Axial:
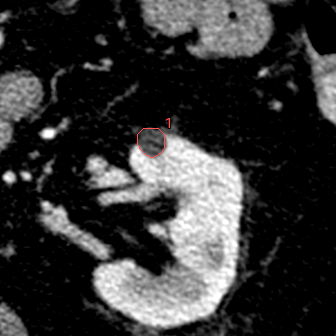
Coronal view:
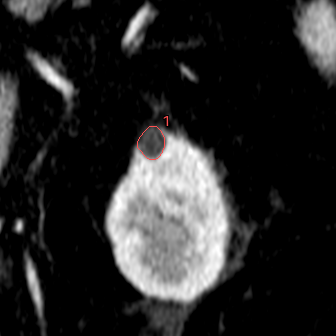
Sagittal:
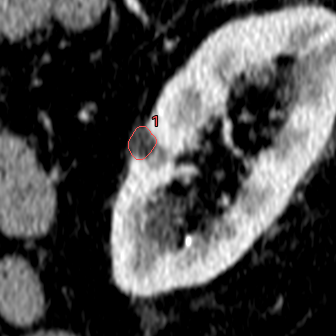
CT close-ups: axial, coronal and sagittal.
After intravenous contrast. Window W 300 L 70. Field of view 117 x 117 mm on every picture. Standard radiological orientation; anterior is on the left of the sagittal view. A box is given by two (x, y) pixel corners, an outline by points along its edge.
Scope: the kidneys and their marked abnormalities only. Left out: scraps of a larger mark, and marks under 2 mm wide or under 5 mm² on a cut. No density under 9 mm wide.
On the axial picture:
Left kidney tissue: outline (162, 130) (170, 130) (178, 136) (188, 141) (192, 141) (207, 152) (212, 152) (218, 156) (224, 157) (239, 172) (242, 178) (244, 201) (242, 203) (242, 218) (240, 221) (240, 257) (235, 266) (233, 286) (228, 295) (224, 297) (215, 309) (203, 318) (197, 318) (180, 325) (150, 327) (148, 325) (142, 325) (126, 314) (114, 309) (99, 294) (98, 288) (94, 284) (94, 274) (101, 262) (106, 262) (108, 260) (121, 260) (127, 258) (129, 260) (134, 260) (151, 271) (159, 271) (169, 266) (174, 261) (177, 253) (177, 246) (172, 236) (172, 229) (179, 218) (181, 211) (188, 202) (188, 196) (180, 188) (175, 188) (173, 186) (160, 186) (156, 188) (145, 183) (132, 170) (132, 165) (130, 163) (130, 152) (136, 142) (141, 148) (151, 156) (160, 152) (163, 148), cut through its mid portion.
1. Focal abnormality of the left kidney, anterior part, 10 x 9 mm, mean about 5 HU, near water density.
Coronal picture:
Left kidney tissue: outline (161, 128) (177, 131) (207, 155) (219, 181) (219, 186) (230, 220) (230, 231) (223, 255) (221, 273) (211, 289) (205, 292) (201, 298) (188, 309) (160, 300) (150, 300) (135, 284) (130, 282) (121, 272) (108, 231) (108, 217) (111, 202) (123, 176) (132, 164) (136, 149) (141, 149) (150, 158) (157, 157) (163, 147) (163, 139) (160, 133).
1. 11 x 8 mm focal abnormality of the left kidney.
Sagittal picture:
Left kidney tissue: outline (304, 3) (314, 3) (326, 7) (335, 15) (335, 119) (332, 125) (329, 140) (318, 161) (300, 181) (291, 199) (274, 224) (268, 230) (263, 232) (243, 256) (238, 258) (235, 263) (228, 267) (223, 273) (217, 275) (208, 283) (188, 290) (166, 292) (148, 300) (133, 299) (116, 285) (113, 278) (111, 239) (114, 202) (130, 167) (130, 156) (134, 155) (138, 158) (144, 157) (155, 143) (154, 139) (148, 131) (148, 126) (152, 117) (152, 112) (165, 86) (194, 55) (208, 35) (220, 26) (241, 16) (266, 16) (285, 8) (296, 7).
1. 11 x 8 mm focal abnormality of the left kidney, anterior mid portion.
The focal abnormality at (137, 128)-(165, 158) (axial), (137, 126)-(165, 160) (coronal) and (128, 126)-(157, 160) (sagittal) is one and the same: left kidney, anterior mid portion, 8 x 9 x 10 mm (transverse x AP x craniocaudal).